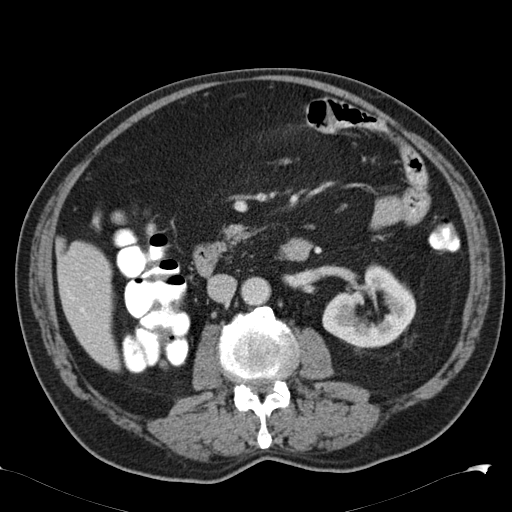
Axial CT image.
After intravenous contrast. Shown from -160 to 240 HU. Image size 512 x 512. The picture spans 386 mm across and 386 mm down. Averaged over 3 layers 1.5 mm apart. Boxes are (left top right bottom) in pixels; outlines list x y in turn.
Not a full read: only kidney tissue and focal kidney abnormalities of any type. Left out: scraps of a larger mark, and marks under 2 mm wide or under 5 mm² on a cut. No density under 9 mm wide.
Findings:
There is no right kidney. Left kidney tissue: outline (374 265 376 267 381 267 389 271 398 280 400 284 402 284 409 290 415 301 415 314 410 325 397 340 387 345 378 346 377 348 362 348 349 344 348 342 341 340 339 337 334 336 332 333 326 330 323 326 323 315 326 306 329 304 329 302 338 294 345 293 354 294 357 298 357 304 355 306 354 311 360 322 363 322 364 324 371 326 375 325 381 321 389 312 389 306 386 303 384 294 380 290 372 291 365 279 367 269 373 267).
The left kidney shows no marked lesion here.